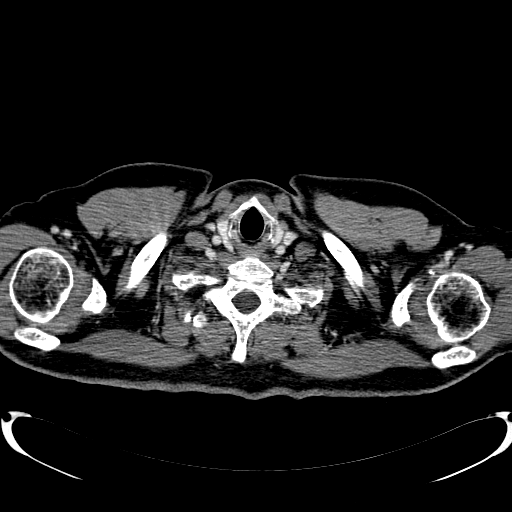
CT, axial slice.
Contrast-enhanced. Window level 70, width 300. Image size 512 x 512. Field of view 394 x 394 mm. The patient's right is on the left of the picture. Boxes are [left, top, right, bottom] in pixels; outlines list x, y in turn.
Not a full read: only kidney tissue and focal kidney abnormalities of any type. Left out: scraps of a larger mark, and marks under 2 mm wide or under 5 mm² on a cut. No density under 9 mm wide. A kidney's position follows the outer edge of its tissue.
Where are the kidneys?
The slice lies above the level of the kidneys, by roughly 26 cm; no kidney tissue is cut.
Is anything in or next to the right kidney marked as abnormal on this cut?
No.
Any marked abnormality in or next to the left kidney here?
No.